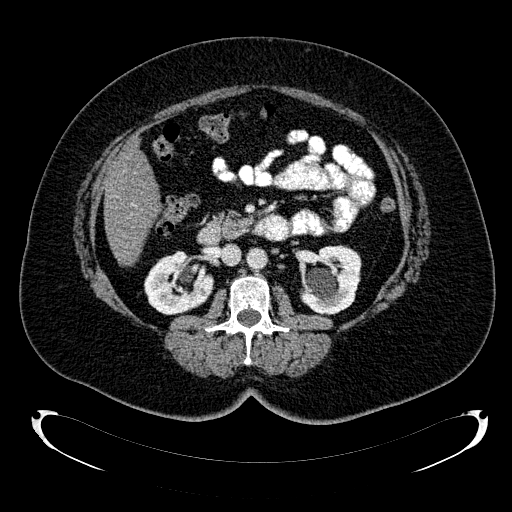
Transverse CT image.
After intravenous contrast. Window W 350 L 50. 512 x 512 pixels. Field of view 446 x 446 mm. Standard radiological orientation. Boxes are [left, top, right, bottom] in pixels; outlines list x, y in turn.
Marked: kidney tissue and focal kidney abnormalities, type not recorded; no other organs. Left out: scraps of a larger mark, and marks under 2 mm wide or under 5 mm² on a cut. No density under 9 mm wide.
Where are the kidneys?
Right kidney [143, 249, 216, 316], cut through its interpolar region. Left kidney tissue: outline [331, 246, 347, 247, 354, 250, 360, 258, 360, 270, 359, 282, 354, 302, 348, 308, 335, 314, 327, 315, 325, 313, 318, 313, 313, 311, 301, 300, 301, 294, 310, 292, 320, 297, 334, 294, 338, 291, 340, 286, 338, 277, 342, 271, 340, 264, 335, 260, 328, 260, 319, 257, 320, 249], at the level of its interpolar region.
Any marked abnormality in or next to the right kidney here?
Yes. The right kidney has a lesion of 6 x 4 mm, medial part, at [200, 287, 208, 295].
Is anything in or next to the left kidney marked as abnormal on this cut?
Yes. Marked area at the sinus of the left kidney, outline [319, 267, 329, 268, 335, 277, 335, 286, 331, 292, 327, 294, 320, 294, 318, 292, 314, 291, 312, 288, 311, 273, 313, 270]; possibly part of the collecting system rather than a lesion; average density 10 HU, close to water in density.